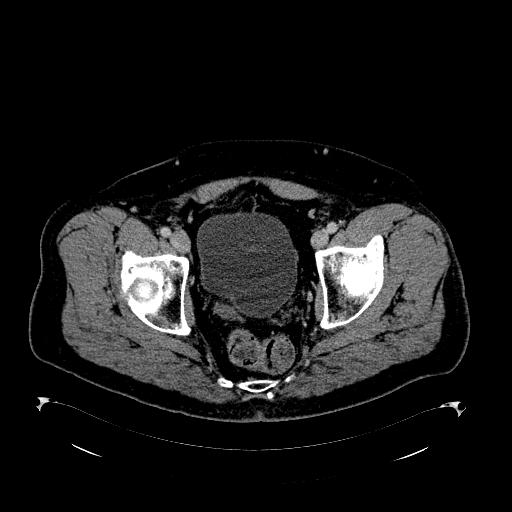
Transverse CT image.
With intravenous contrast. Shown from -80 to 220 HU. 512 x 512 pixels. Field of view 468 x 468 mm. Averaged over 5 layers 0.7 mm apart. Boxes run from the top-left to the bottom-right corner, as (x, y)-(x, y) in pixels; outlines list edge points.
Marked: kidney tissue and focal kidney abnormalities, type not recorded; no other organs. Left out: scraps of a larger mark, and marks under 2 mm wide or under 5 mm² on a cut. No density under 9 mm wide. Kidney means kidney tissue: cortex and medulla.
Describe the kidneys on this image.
This slice is roughly 19 cm below the level of the kidneys and shows no kidney.